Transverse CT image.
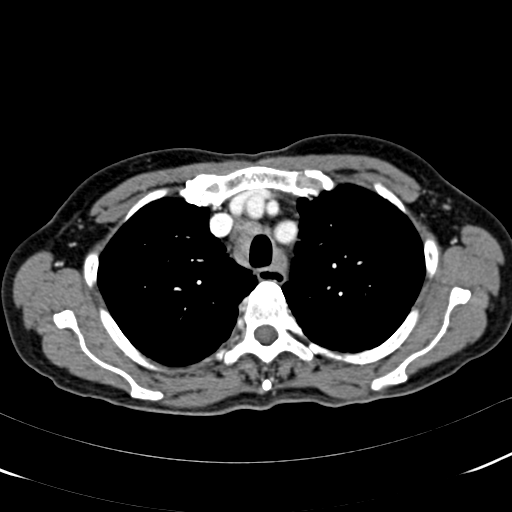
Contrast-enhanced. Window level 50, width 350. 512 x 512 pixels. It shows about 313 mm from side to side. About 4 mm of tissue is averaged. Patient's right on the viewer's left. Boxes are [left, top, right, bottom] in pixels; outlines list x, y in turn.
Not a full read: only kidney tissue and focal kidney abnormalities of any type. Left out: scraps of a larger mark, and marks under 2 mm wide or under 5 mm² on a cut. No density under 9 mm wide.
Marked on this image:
No kidney is on this slice, which lies about 18 cm above the level of the kidneys.